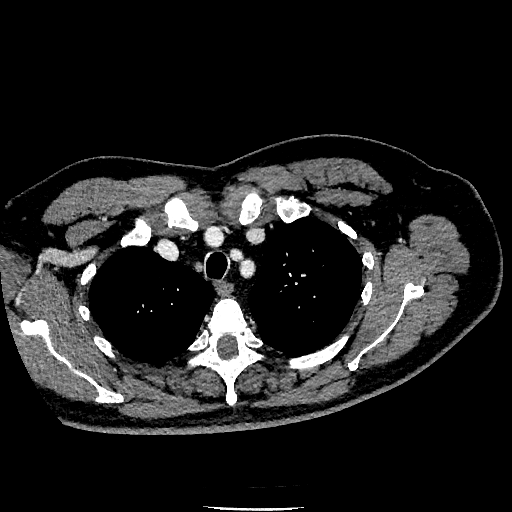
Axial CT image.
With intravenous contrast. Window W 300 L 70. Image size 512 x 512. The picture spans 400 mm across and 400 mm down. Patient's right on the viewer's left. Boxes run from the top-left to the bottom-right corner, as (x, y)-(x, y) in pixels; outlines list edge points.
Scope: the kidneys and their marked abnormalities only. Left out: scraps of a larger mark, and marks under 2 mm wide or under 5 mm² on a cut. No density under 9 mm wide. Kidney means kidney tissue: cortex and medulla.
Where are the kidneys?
This slice is roughly 20 cm above the level of the kidney and shows no kidney.
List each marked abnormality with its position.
None.